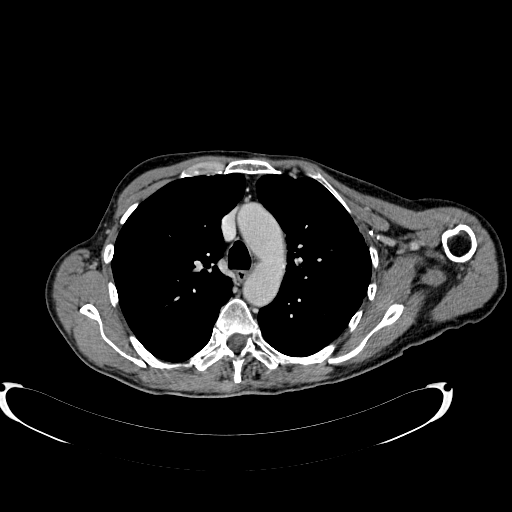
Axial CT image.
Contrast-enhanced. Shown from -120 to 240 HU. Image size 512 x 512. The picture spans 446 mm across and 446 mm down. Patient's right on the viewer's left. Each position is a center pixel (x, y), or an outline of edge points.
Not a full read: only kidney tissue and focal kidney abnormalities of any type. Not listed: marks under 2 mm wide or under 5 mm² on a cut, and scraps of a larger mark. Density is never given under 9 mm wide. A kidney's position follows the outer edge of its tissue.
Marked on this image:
This slice is roughly 21 cm above the level of the kidneys and shows no kidney.